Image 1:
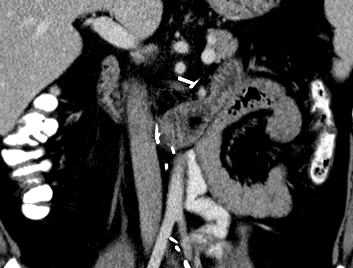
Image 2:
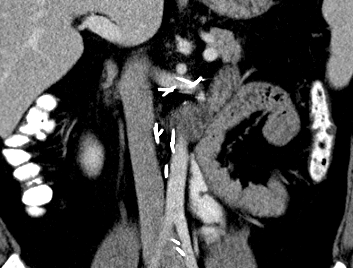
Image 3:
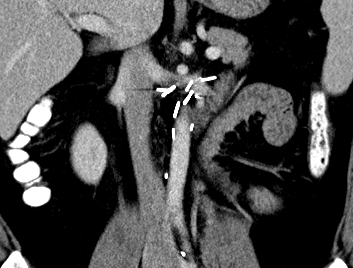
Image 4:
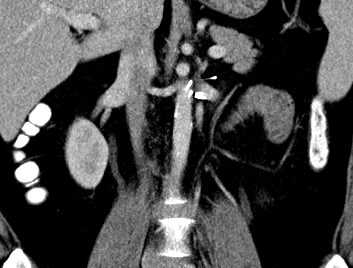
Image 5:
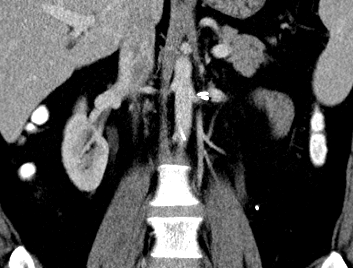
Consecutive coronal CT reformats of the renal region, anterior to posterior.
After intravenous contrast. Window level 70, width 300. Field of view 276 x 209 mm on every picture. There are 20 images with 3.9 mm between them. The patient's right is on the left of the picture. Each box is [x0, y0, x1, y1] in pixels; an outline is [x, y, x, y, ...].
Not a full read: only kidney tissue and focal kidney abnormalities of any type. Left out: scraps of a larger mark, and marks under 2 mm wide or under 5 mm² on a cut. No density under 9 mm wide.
The right kidney comes into view on image 2. On image 5, right kidney [60, 99, 111, 194]. No lesion is marked on images 1 to 5.
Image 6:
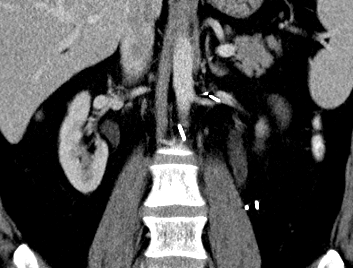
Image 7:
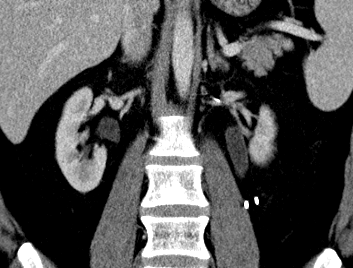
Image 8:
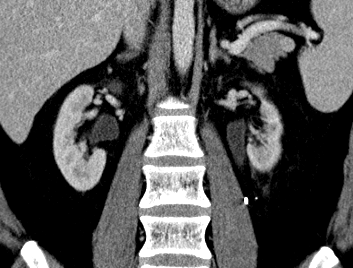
Left kidney: first seen on image 6. Image 7: right kidney [54, 86, 109, 196] and left kidney [246, 105, 279, 167]. Images 6 to 8: no lesion recorded.
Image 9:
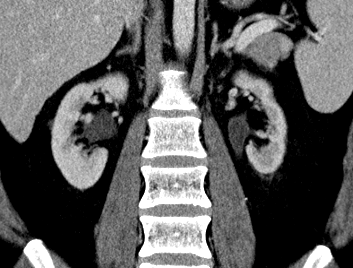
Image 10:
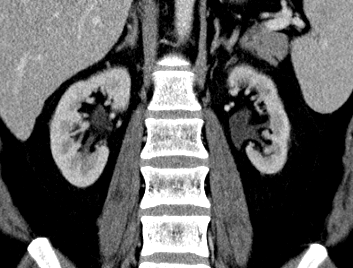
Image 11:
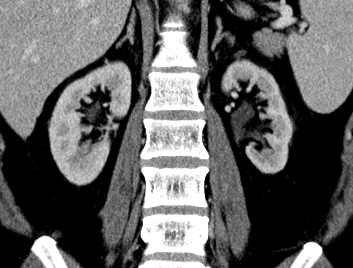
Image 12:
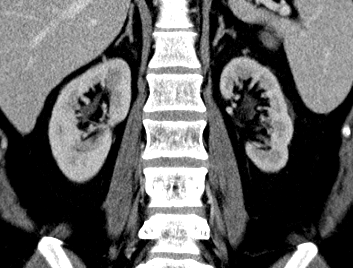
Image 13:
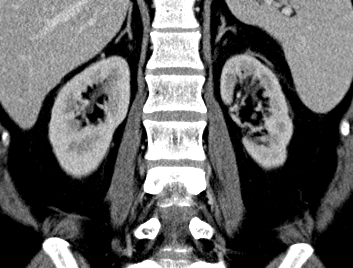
On image 9, right kidney [50, 72, 130, 192] and left kidney [231, 70, 289, 176]. Images 9 to 13: no lesion recorded.
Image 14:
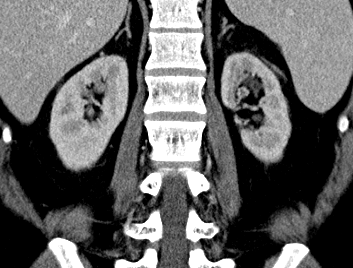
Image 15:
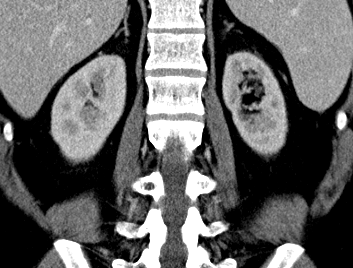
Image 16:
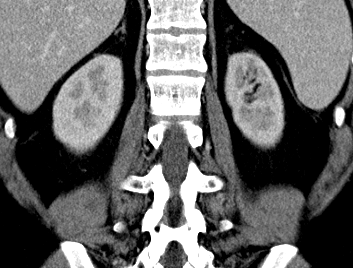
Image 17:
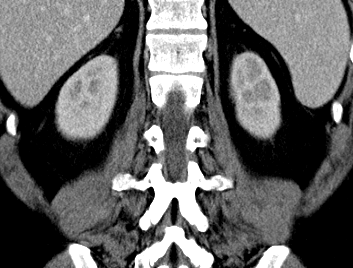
Image 14: right kidney [48, 53, 130, 172] and left kidney [218, 50, 294, 165]. No lesion is marked on images 14 to 17.
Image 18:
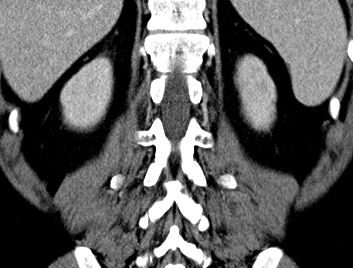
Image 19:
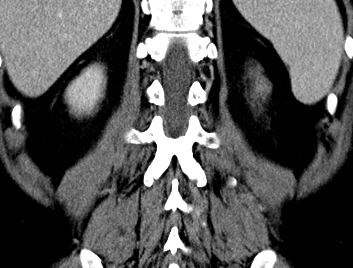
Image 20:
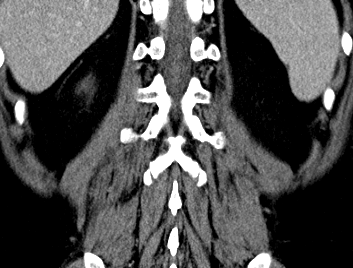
No lesion is marked on images 18 to 20. Left kidney: last seen on image 19. The right kidney ends on image 19.
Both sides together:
Right kidney: about 12 cm long, about 150 mL of kidney tissue, no marked lesions.
Left kidney: about 10 cm long, about 90 mL of kidney tissue, no marked lesions.